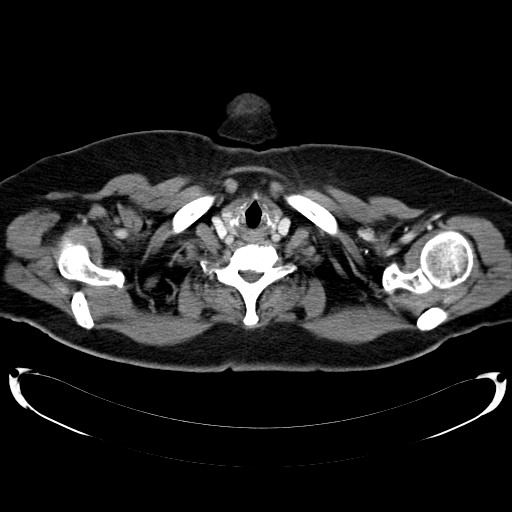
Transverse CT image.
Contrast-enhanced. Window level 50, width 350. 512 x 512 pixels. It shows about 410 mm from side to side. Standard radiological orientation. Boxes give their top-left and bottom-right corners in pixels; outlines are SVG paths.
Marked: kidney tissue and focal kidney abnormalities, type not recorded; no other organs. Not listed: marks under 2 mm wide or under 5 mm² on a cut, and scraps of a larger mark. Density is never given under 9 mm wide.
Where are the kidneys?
This slice is roughly 33 cm above the level of the kidney and shows no kidney.
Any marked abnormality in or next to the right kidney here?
No.
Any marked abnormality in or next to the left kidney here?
No.